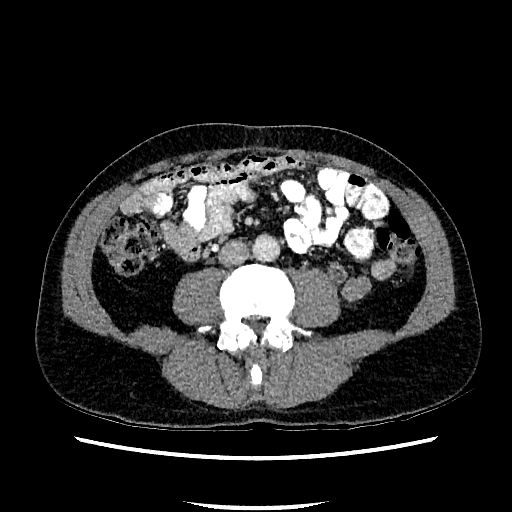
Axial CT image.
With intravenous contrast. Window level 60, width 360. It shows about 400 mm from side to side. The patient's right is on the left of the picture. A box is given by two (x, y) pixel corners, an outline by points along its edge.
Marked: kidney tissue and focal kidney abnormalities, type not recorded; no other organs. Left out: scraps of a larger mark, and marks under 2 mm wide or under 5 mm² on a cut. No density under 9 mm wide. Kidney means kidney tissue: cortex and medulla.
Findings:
The slice lies below the level of the kidneys, by about 3 cm; no kidney tissue is cut.